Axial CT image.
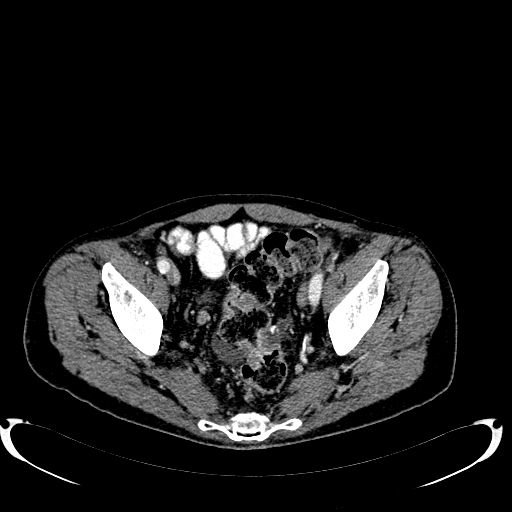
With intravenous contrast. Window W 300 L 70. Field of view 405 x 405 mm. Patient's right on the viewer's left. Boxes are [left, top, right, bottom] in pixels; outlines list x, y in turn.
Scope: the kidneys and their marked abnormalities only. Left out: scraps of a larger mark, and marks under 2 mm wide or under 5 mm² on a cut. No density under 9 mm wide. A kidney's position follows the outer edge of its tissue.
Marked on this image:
The slice lies below the level of the kidney, by about 11 cm; no kidney tissue is cut.